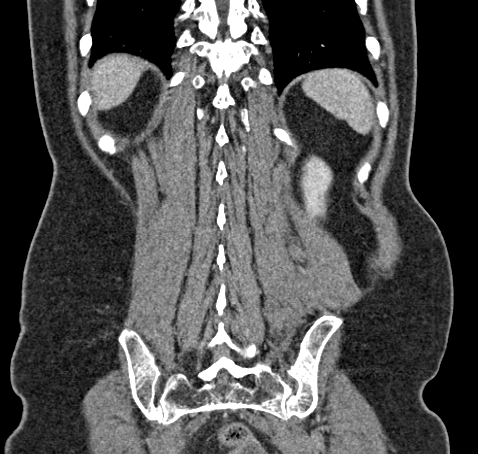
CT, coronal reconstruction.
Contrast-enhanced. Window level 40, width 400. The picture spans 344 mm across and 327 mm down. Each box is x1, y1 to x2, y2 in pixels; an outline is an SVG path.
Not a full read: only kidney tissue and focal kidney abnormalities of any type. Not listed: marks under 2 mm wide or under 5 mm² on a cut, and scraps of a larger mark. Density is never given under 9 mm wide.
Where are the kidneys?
No right kidney on this image. Left kidney tissue: x1=298 y1=153 x2=335 y2=221.
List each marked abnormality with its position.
The left kidney shows no marked focal abnormality here.